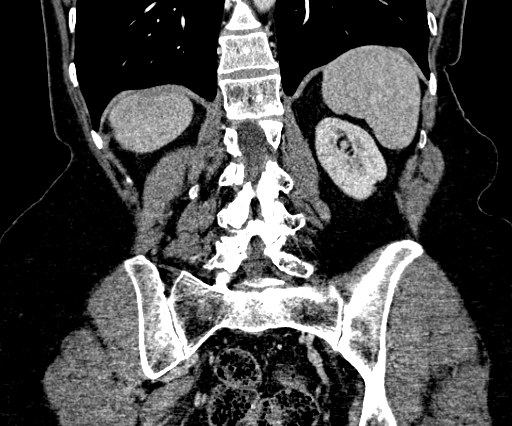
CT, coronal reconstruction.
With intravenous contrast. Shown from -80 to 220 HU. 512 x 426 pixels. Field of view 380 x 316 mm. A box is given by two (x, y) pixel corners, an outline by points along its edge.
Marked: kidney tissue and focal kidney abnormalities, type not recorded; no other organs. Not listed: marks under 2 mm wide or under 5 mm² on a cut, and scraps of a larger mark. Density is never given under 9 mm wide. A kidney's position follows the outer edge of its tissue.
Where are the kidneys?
The right kidney is not seen on this cut. Left kidney tissue: (313, 115)-(389, 200).
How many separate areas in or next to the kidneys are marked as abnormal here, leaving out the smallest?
None.
No focal abnormality is marked in the left kidney on this image.